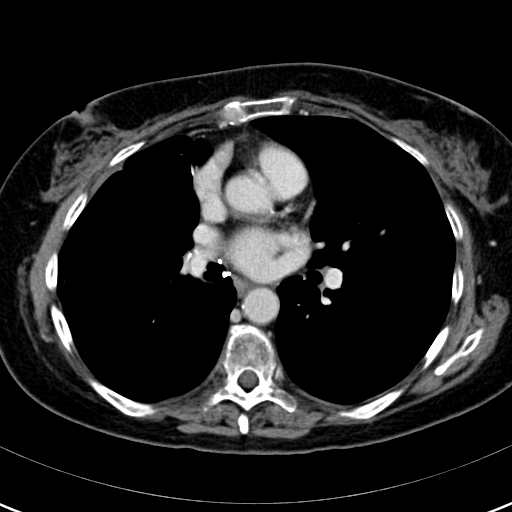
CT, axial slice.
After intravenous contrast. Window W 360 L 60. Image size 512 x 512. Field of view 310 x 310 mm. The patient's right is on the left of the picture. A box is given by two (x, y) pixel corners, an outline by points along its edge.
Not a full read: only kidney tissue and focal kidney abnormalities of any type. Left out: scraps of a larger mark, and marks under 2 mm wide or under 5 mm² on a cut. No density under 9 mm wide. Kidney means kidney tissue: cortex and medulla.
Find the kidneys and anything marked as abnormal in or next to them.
The slice lies above the level of the kidneys, by roughly 12 cm; no kidney tissue is cut.